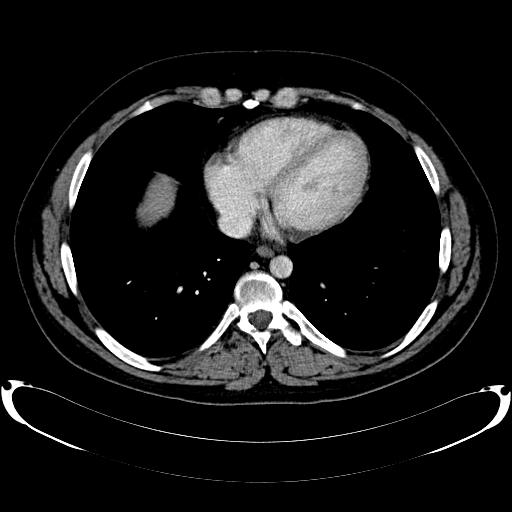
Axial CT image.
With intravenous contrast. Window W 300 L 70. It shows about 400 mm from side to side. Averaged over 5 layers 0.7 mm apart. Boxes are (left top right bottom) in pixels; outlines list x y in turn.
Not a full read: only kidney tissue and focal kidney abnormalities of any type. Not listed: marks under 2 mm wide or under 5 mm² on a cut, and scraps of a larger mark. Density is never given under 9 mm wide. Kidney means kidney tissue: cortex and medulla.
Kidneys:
The slice lies above the level of the kidneys, by roughly 10 cm; no kidney tissue is cut.